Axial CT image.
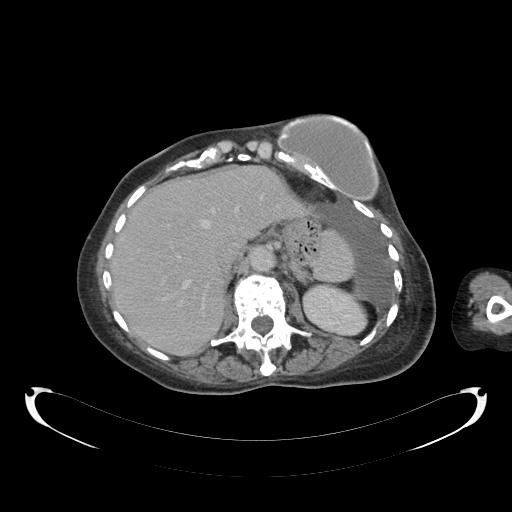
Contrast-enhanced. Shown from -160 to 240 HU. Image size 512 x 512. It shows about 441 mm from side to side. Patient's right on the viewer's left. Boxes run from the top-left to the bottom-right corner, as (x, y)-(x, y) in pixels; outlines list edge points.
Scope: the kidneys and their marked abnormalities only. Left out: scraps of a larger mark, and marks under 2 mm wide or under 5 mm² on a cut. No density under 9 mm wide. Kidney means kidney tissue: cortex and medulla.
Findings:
No right kidney on this image. Left kidney tissue: outline (317, 285) (330, 285) (334, 288) (343, 290) (350, 294) (362, 307) (366, 316) (366, 327) (354, 336) (343, 336) (338, 335) (337, 333) (325, 331) (310, 322) (305, 314) (303, 298) (309, 289); the slice crosses its upper pole.
No focal abnormality is marked in the left kidney on this image.